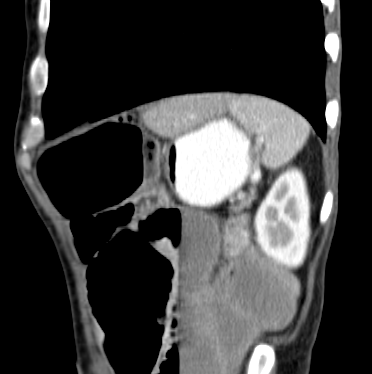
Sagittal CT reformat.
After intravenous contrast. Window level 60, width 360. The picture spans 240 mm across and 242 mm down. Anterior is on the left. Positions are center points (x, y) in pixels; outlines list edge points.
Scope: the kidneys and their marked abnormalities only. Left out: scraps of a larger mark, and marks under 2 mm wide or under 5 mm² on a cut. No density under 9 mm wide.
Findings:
Left kidney tissue: outline (291, 171) (299, 171) (301, 173) (308, 195) (309, 231) (307, 236) (307, 248) (300, 266) (297, 267) (286, 267) (271, 258) (258, 243) (258, 234) (256, 229) (258, 212) (269, 195) (270, 191) (283, 175).
No focal abnormality is marked in the left kidney on this image.